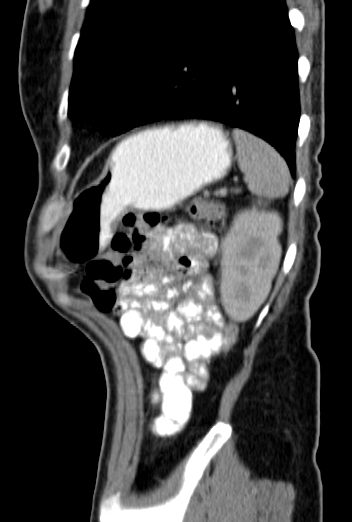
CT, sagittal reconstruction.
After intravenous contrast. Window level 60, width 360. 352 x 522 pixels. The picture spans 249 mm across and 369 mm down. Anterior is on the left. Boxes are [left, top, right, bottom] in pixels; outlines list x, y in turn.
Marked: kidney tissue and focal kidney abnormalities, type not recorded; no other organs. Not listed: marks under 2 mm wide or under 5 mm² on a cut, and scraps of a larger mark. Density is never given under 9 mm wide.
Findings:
Left kidney [217, 206, 285, 325].
No focal abnormality is recorded in the left kidney on this cut.